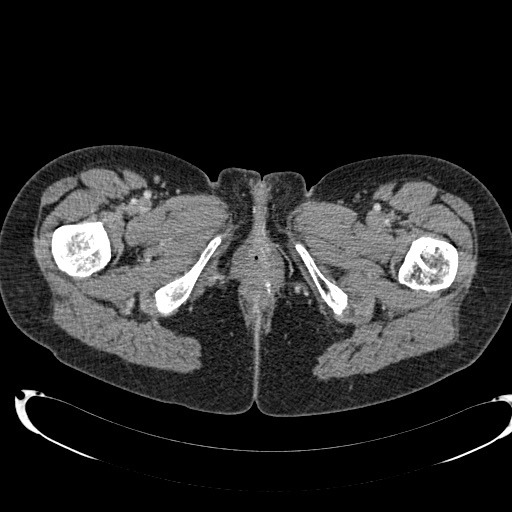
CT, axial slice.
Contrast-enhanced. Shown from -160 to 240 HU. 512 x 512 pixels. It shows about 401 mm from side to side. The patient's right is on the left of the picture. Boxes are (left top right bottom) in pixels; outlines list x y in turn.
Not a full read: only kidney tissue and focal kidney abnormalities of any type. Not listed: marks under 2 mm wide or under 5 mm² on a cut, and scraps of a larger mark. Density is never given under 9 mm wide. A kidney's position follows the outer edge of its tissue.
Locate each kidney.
No kidney is on this slice, which lies about 19 cm below the level of the kidneys.
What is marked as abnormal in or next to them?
None.